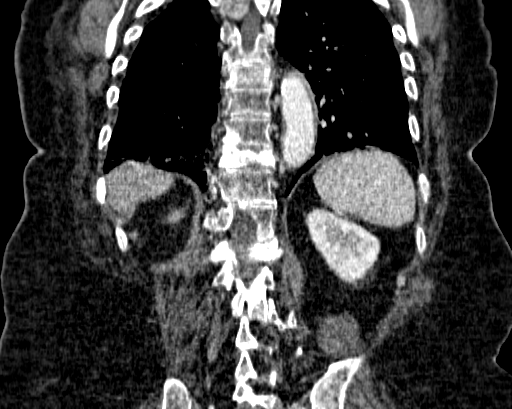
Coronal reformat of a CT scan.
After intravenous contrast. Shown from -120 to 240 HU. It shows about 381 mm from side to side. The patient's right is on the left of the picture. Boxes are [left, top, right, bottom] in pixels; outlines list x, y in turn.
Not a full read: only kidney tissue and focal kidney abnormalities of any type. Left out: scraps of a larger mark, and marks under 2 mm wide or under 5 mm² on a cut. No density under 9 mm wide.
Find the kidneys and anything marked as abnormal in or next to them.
Right kidney tissue: [168, 210, 184, 224]. Left kidney tissue: [306, 208, 382, 286].
No lesion is recorded in either kidney on this cut.